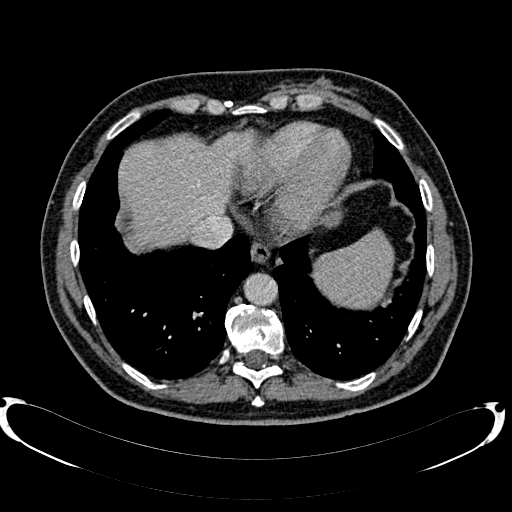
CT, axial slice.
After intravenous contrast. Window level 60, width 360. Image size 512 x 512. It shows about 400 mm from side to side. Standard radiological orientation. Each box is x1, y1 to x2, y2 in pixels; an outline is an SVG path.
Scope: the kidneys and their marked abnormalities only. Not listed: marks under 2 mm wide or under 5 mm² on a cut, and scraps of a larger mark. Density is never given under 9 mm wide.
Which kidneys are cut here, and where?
No kidney is on this slice, which lies about 4 cm above the level of the kidneys.
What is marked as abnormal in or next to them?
None.